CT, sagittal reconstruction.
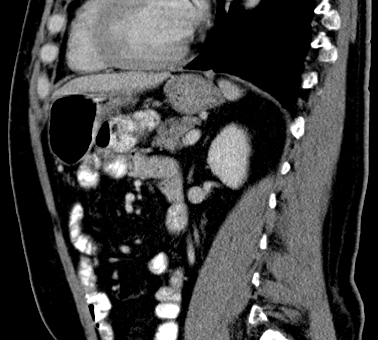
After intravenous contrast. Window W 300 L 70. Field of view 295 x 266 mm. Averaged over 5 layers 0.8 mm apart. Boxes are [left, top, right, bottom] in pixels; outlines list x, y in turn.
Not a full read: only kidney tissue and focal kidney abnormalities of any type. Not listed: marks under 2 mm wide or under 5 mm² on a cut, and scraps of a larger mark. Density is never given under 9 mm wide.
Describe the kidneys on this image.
Left kidney tissue: [207, 123, 253, 189].
The left kidney shows no marked focal abnormality here.